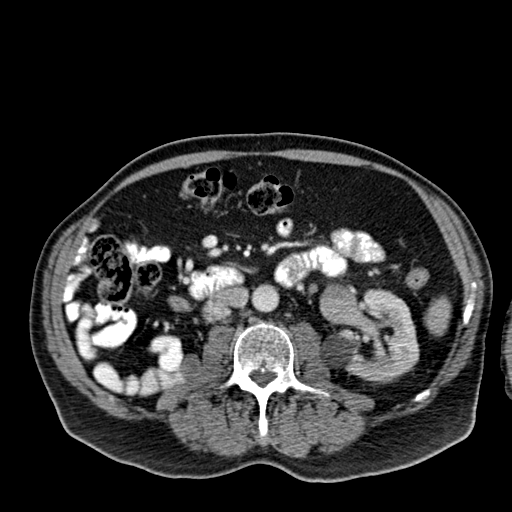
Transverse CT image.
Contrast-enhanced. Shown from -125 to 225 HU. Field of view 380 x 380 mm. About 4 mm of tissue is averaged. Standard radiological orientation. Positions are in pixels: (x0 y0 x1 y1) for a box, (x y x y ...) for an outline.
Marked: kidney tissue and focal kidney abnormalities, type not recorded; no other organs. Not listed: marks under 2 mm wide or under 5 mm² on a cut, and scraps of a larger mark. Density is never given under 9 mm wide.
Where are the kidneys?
The right renal parenchyma is at (203 299 232 321), as outlined; it is close to the midline and possibly not kidney. Left kidney tissue: outline (369 290 385 290 396 295 406 304 412 316 412 321 415 327 419 347 419 357 415 366 404 374 387 381 368 381 354 375 347 370 342 369 354 356 355 345 347 337 340 334 336 335 337 332 350 330 356 334 359 334 359 343 363 354 370 359 376 359 381 355 386 355 390 348 391 334 393 334 393 325 389 321 389 318 385 317 385 315 375 315 370 312 368 309 369 307 366 306 369 304 365 303 364 299 365 293); the slice crosses its mid portion.
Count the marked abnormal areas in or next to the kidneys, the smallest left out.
One.
- The left kidney has a focal abnormality of 28 by 26 mm, medial part, at (317 333 356 370); average density -10 HU, darker than the nearby kidney tissue (about 65 HU).
The right kidney shows no marked focal abnormality here.